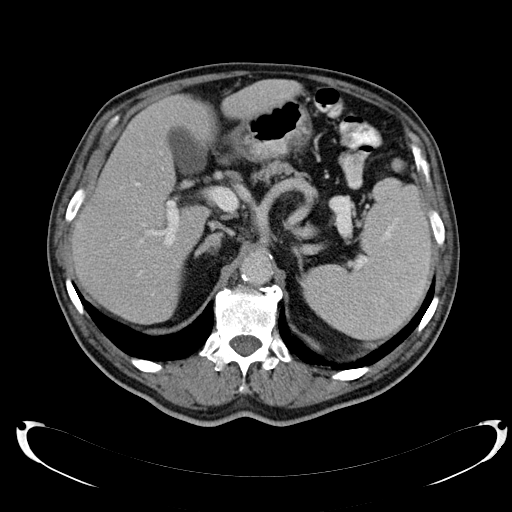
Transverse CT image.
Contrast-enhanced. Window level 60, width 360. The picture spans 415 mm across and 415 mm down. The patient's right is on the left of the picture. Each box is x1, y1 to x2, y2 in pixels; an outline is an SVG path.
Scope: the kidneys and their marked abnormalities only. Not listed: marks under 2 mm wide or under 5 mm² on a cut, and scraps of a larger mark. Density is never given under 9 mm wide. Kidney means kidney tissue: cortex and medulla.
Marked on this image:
No kidney is on this slice, which lies less than 3 cm above the level of the kidneys.